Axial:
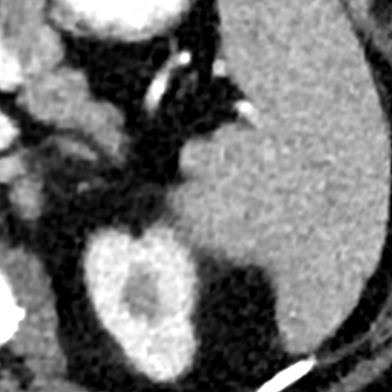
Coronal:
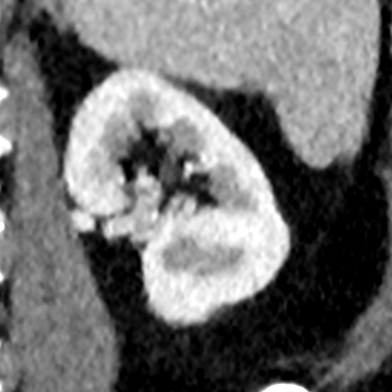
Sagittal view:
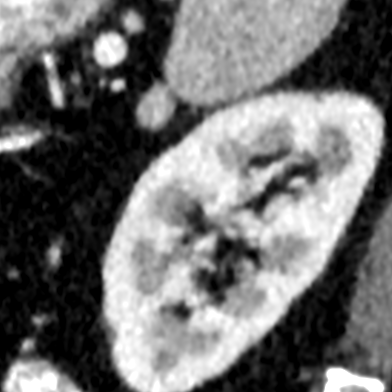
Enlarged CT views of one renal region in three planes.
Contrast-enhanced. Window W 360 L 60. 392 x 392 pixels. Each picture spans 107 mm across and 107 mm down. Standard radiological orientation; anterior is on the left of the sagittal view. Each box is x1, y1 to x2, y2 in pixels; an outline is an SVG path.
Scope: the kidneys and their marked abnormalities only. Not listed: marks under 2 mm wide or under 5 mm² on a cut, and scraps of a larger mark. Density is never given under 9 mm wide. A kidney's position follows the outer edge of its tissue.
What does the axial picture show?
Left kidney x1=82 y1=227 x2=200 y2=384, cut through its upper pole.
The left kidney shows no marked focal abnormality here.
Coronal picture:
The left renal parenchyma is at x1=63 y1=65 x2=294 y2=324.
No focal abnormality is marked in the left kidney on this image.
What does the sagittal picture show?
Left kidney tissue: x1=99 y1=87 x2=387 y2=391.
No focal abnormality is marked in the left kidney on this image.